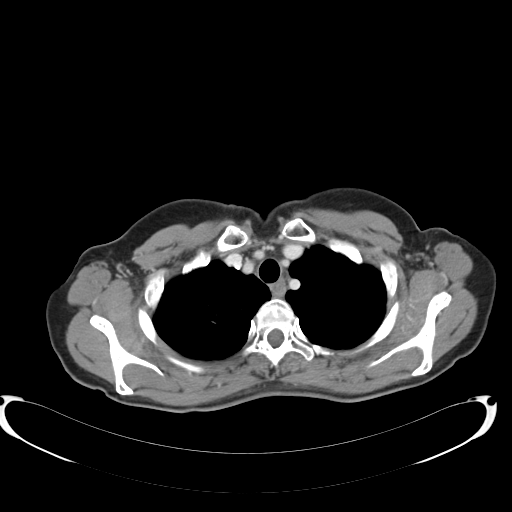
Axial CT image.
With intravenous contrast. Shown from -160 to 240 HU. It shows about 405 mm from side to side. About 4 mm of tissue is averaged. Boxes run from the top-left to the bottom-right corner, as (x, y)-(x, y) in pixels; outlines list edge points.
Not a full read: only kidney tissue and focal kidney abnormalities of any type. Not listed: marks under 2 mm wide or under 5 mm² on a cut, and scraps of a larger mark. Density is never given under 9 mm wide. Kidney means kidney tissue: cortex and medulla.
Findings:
The slice lies above the level of the kidney, by about 23 cm; no kidney tissue is cut.